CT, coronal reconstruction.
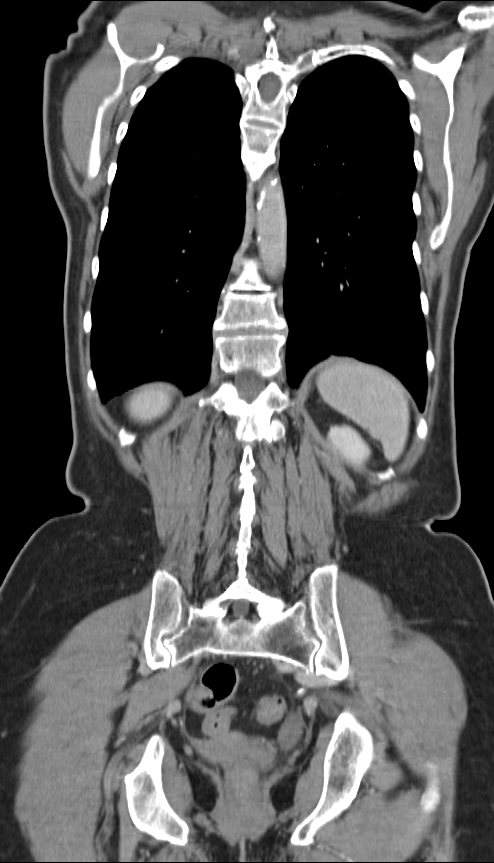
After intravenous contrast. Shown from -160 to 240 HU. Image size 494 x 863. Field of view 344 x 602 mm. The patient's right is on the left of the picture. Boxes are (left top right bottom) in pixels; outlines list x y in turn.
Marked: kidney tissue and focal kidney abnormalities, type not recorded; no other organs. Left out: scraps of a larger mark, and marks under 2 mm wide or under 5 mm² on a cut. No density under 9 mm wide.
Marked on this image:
The right kidney is not seen on this cut. Left kidney tissue: outline (343 426 347 426 357 431 369 448 370 452 369 458 362 467 355 467 349 464 333 447 328 438 329 432 332 428).
No abnormality is recorded in the left kidney on this cut.